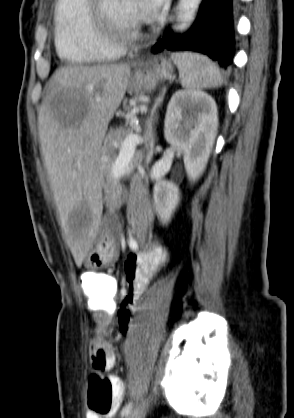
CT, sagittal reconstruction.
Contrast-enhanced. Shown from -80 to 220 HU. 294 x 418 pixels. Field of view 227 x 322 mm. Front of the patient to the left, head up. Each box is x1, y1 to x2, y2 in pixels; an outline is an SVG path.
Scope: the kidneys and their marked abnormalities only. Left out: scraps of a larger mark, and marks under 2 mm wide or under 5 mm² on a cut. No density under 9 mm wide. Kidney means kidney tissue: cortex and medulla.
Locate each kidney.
Left kidney tissue: in two parts, outline M161 179L171 181L179 189L177 192V196L179 199V202L177 203L178 206L174 210L170 218V221L168 223H164L161 221L159 215L156 211L157 208L154 202L155 197L154 189L156 183Z and outline M190 88L200 89L212 97L216 105L215 109L218 119L217 139L200 176L195 180H192L187 175L186 163L181 152L170 146L166 140L165 117L167 115L169 103L172 97L178 91Z.
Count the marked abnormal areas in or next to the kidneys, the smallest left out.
None.
The left kidney shows no marked lesion here.